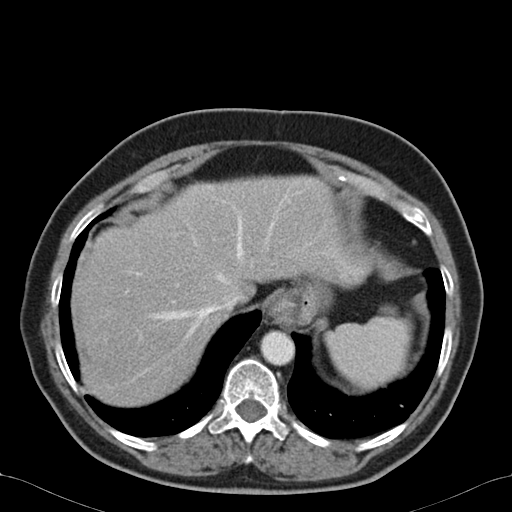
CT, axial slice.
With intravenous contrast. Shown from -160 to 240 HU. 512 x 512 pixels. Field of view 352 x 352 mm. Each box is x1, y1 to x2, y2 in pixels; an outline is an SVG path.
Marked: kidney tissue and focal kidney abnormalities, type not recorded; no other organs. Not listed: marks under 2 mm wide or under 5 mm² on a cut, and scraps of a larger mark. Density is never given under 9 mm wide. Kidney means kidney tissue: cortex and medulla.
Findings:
No kidney is on this slice, which lies roughly 5 cm above the level of the kidney.